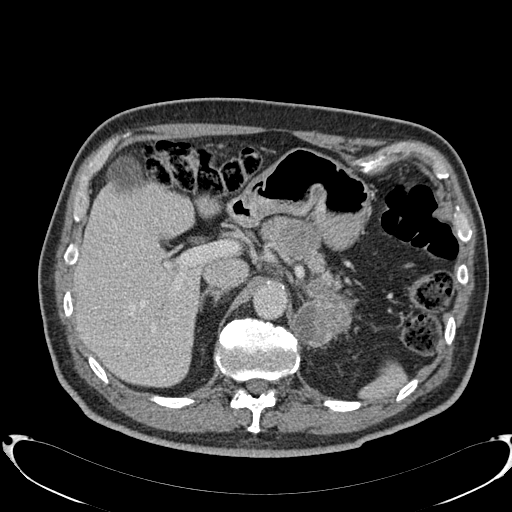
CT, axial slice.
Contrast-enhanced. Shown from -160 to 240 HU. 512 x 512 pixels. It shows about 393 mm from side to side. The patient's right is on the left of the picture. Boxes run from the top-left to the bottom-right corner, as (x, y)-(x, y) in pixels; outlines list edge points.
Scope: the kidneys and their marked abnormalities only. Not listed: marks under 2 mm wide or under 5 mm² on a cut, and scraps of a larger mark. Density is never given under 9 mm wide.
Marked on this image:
No kidney is on this slice, which lies less than 3 cm above the level of the kidneys.